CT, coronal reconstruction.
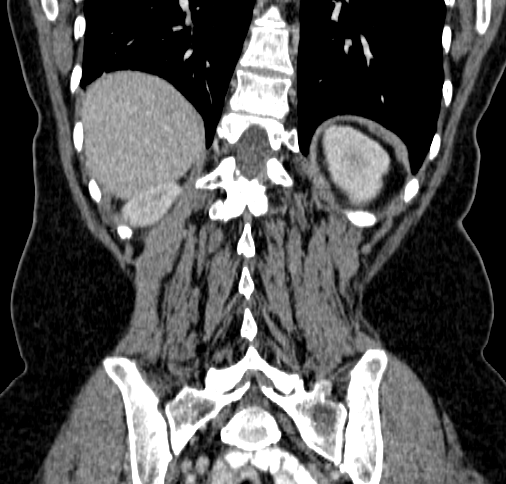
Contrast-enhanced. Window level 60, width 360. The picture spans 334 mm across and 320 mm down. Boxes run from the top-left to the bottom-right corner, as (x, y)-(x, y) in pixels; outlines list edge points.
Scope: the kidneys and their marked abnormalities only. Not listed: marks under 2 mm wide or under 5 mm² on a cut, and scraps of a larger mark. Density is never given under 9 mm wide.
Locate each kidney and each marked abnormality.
Right kidney (121, 180)-(184, 229). The left renal parenchyma is at (322, 125)-(392, 206).
No focal abnormality is marked in either kidney on this image.